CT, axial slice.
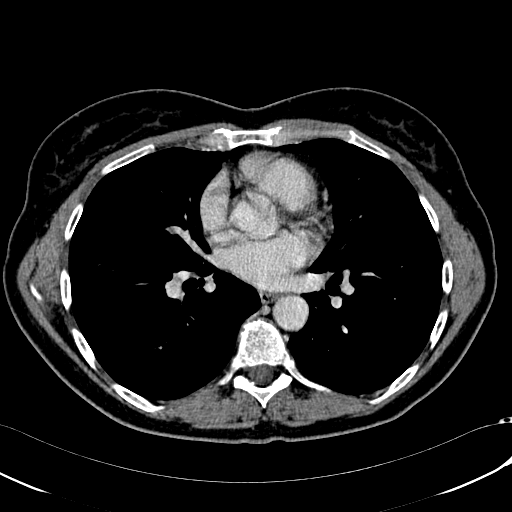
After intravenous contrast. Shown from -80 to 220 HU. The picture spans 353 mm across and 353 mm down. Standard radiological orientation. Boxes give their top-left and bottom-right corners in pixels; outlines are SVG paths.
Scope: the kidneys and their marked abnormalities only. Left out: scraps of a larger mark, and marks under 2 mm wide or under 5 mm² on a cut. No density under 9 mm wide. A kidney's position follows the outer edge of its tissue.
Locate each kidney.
No kidney is on this slice, which lies about 12 cm above the level of the kidneys.
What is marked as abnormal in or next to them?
None.